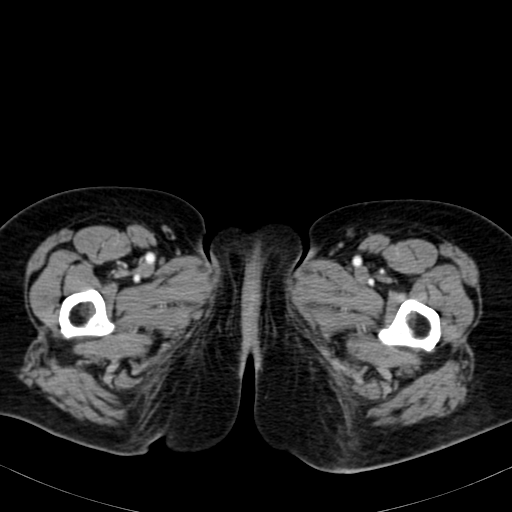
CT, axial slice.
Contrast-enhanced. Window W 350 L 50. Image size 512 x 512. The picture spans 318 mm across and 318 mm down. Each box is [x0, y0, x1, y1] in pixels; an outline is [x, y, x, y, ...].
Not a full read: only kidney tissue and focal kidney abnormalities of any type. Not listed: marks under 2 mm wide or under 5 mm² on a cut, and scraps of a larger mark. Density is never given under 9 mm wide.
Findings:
This slice is about 25 cm below the level of the kidneys and shows no kidney.